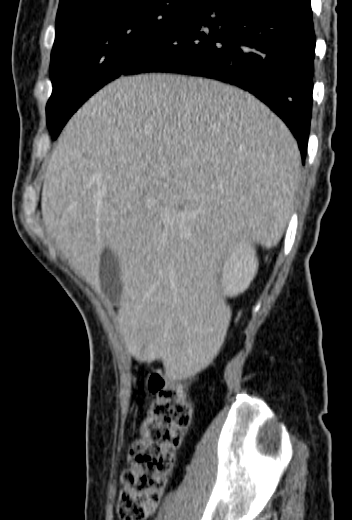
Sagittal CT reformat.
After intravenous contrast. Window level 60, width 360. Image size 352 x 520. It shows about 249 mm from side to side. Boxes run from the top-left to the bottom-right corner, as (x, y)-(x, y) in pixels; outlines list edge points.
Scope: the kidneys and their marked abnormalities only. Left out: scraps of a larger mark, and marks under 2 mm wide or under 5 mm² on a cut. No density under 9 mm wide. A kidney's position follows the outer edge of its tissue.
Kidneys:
Right kidney tissue: outline (239, 244) (245, 244) (255, 251) (257, 257) (257, 265) (253, 280) (238, 293) (229, 293) (224, 290) (225, 264) (230, 255) (235, 251).
No abnormality is recorded in the right kidney on this cut.